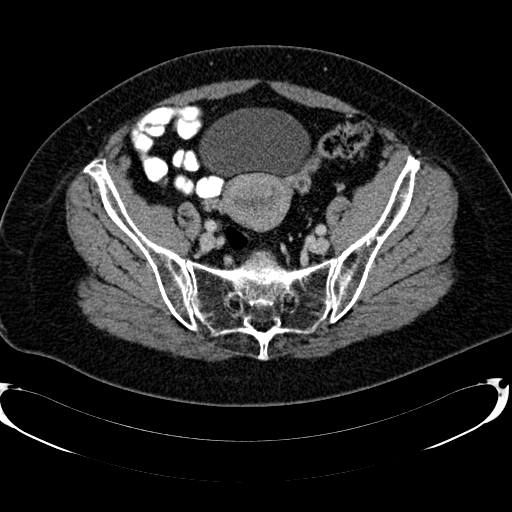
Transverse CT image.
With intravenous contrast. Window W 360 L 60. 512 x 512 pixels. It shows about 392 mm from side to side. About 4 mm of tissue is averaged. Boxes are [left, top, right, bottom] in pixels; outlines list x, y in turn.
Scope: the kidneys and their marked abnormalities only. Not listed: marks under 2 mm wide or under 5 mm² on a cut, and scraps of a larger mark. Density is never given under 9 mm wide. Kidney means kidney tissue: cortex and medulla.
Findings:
No kidney is on this slice, which lies roughly 9 cm below the level of the kidneys.